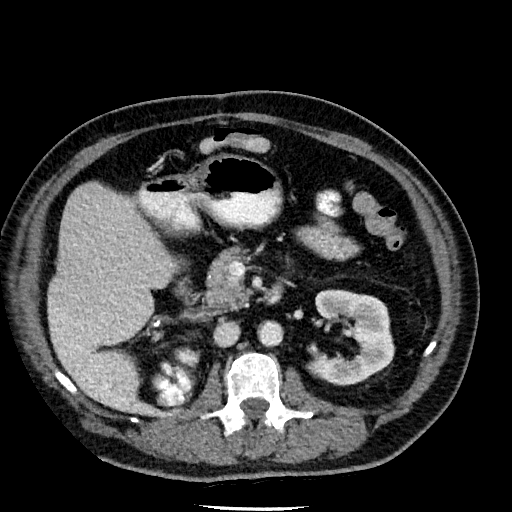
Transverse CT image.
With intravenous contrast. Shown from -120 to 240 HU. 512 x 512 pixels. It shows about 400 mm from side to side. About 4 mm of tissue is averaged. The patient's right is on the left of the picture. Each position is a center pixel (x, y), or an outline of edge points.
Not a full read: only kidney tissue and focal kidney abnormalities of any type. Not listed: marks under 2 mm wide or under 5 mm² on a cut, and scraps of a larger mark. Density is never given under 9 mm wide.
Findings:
The right renal fossa holds no kidney. Left kidney tissue: outline (333, 290) (344, 290) (352, 292) (355, 295) (368, 295) (380, 300) (386, 308) (386, 313) (389, 322) (389, 331) (393, 345) (393, 356) (390, 363) (379, 372) (373, 374) (362, 381) (352, 384) (337, 384) (330, 382) (319, 377) (310, 369) (312, 362) (316, 362) (321, 359) (339, 359) (346, 362) (351, 362) (356, 356) (359, 356) (361, 354) (361, 345) (355, 337) (356, 321) (353, 318) (347, 317) (341, 313) (339, 314) (337, 317) (328, 318) (320, 314) (317, 309) (316, 298) (318, 294) (321, 292), at the level of its interpolar region.
No focal abnormality is recorded in the left kidney on this cut.